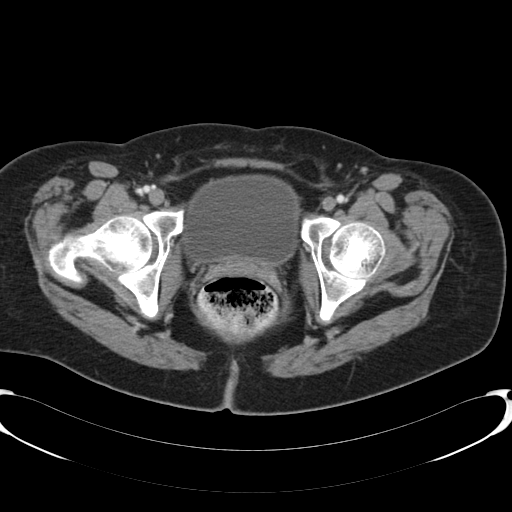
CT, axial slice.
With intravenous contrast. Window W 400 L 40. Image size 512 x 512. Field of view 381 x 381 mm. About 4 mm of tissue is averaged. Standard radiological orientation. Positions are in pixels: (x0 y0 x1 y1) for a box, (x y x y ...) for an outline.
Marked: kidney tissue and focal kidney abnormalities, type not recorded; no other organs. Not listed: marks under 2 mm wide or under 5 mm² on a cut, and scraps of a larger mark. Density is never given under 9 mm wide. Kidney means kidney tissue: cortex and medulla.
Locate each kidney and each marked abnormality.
This slice is about 16 cm below the level of the kidneys and shows no kidney.